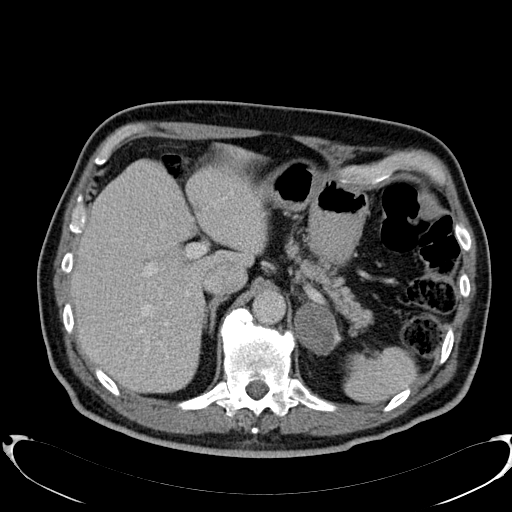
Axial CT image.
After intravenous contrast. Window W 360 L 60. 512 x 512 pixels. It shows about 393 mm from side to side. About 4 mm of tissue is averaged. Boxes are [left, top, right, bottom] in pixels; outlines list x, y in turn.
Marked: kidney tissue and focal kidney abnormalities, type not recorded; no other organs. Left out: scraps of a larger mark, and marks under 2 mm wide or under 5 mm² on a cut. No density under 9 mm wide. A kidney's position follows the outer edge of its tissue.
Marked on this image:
No kidney is on this slice, which lies less than 3 cm above the level of the kidneys.